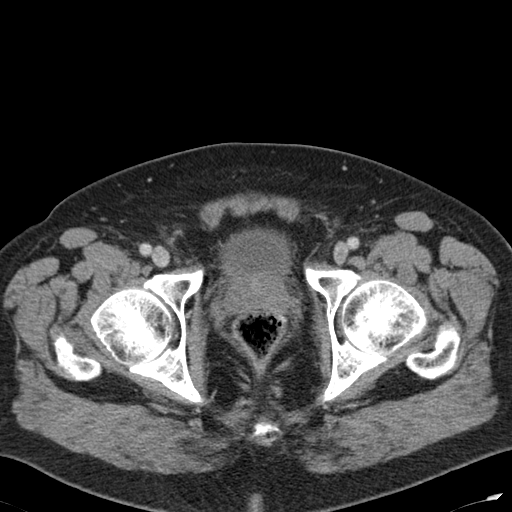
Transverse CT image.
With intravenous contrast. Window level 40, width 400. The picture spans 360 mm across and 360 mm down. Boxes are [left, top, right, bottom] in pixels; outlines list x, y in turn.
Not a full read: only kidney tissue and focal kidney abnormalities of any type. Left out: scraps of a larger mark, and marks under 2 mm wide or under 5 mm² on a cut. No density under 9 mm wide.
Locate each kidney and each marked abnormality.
This slice is roughly 19 cm below the level of the kidneys and shows no kidney.